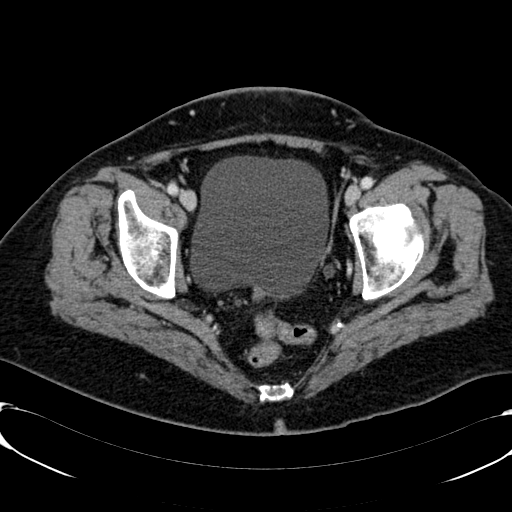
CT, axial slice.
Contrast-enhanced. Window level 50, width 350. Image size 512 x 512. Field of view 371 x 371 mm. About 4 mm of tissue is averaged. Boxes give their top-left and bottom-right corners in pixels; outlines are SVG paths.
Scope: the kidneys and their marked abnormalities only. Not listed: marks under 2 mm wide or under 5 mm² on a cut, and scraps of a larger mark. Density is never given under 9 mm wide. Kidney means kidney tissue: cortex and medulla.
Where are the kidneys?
This slice is about 14 cm below the level of the kidneys and shows no kidney.
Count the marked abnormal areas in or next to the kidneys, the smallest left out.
None.